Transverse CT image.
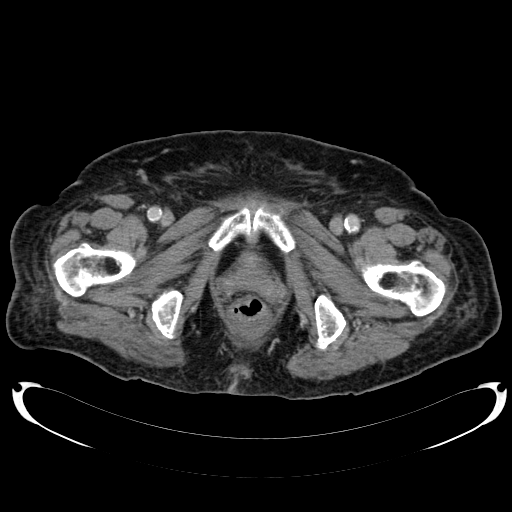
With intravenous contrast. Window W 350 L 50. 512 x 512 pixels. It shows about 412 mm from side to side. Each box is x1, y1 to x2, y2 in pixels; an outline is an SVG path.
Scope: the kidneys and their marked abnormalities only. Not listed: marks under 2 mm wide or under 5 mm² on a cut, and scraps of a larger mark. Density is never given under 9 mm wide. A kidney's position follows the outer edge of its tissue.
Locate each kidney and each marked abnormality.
No kidney is on this slice, which lies roughly 18 cm below the level of the kidneys.